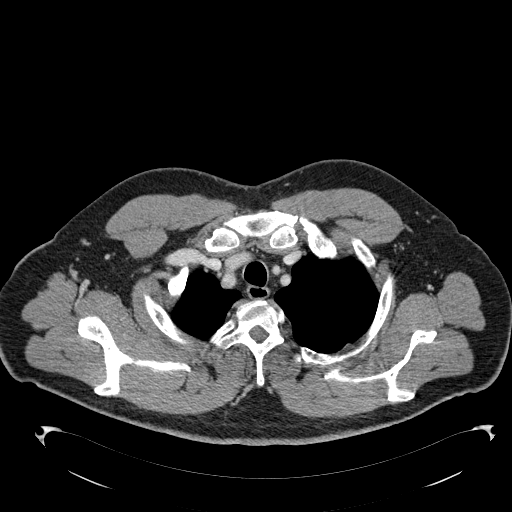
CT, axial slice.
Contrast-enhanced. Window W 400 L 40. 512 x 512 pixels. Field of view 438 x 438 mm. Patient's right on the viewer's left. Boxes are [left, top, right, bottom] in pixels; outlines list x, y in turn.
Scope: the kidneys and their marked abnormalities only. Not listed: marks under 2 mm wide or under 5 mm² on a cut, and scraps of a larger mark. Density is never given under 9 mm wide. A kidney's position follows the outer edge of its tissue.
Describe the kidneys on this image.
No kidney is on this slice, which lies about 25 cm above the level of the kidneys.